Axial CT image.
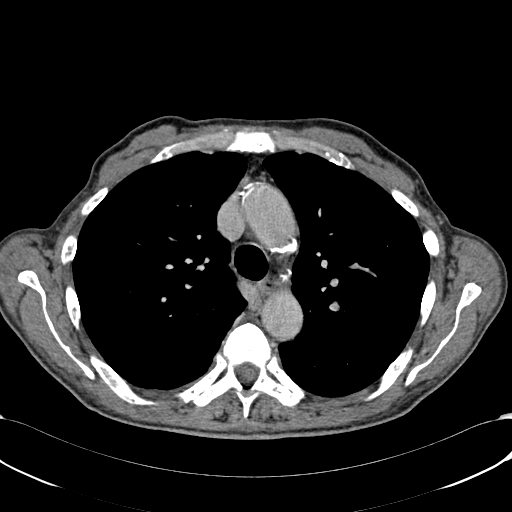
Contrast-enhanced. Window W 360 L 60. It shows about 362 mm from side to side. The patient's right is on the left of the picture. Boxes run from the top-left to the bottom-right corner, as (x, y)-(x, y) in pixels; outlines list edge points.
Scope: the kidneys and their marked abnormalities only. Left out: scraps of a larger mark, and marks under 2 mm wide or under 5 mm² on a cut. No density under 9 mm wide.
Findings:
This slice is about 20 cm above the level of the kidneys and shows no kidney.